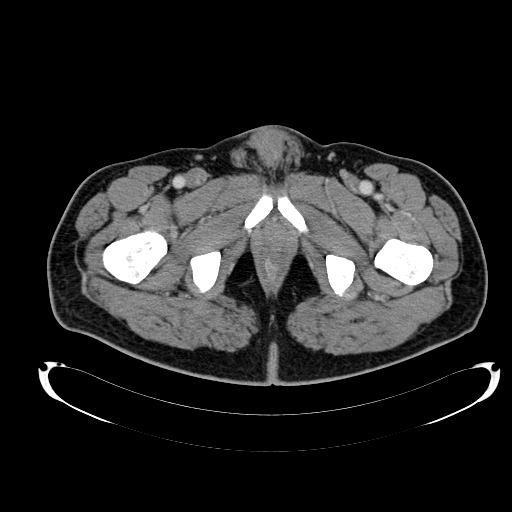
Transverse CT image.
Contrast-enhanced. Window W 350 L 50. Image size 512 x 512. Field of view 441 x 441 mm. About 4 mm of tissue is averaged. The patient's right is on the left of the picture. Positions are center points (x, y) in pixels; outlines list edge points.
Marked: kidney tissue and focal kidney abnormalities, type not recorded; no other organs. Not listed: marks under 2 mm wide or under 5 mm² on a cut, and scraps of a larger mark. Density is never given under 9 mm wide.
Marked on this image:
No kidney is on this slice, which lies roughly 21 cm below the level of the kidneys.